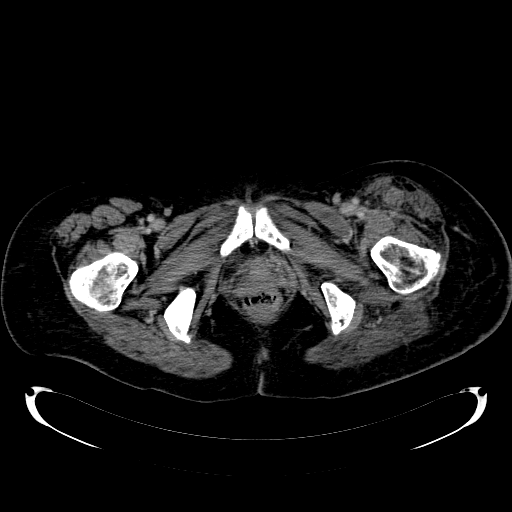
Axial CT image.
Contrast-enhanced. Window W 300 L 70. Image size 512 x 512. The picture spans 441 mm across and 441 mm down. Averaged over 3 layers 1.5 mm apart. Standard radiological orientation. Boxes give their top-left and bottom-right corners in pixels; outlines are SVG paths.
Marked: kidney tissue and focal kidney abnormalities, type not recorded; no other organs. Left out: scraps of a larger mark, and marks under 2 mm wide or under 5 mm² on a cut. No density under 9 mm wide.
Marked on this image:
This slice is about 15 cm below the level of the kidneys and shows no kidney.